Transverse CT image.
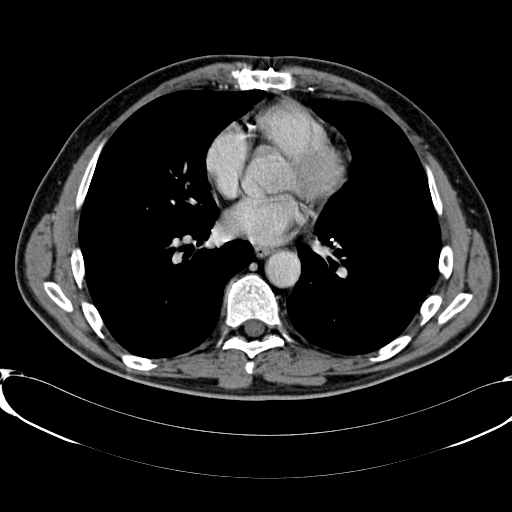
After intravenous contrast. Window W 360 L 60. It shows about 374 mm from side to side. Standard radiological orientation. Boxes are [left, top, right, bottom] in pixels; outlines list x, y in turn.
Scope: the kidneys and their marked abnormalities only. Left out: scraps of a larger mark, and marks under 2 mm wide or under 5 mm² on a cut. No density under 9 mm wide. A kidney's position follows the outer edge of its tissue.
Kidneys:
This slice is about 10 cm above the level of the kidneys and shows no kidney.